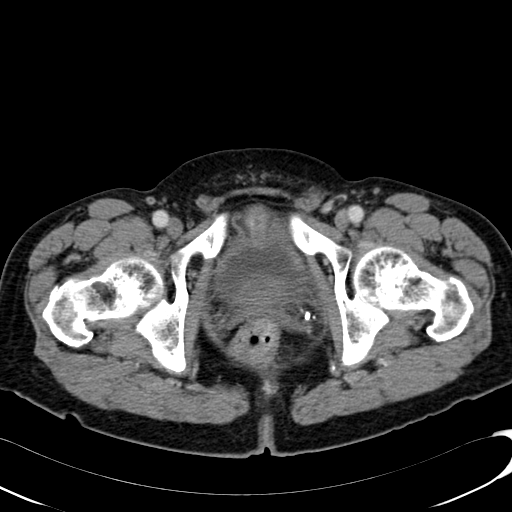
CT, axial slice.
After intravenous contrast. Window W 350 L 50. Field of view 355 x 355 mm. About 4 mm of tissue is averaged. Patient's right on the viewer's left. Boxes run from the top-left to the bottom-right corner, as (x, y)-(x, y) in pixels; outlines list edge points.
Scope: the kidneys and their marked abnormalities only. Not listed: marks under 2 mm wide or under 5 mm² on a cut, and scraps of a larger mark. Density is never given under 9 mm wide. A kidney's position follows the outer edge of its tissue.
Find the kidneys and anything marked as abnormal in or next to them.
No kidney is on this slice, which lies roughly 18 cm below the level of the kidneys.